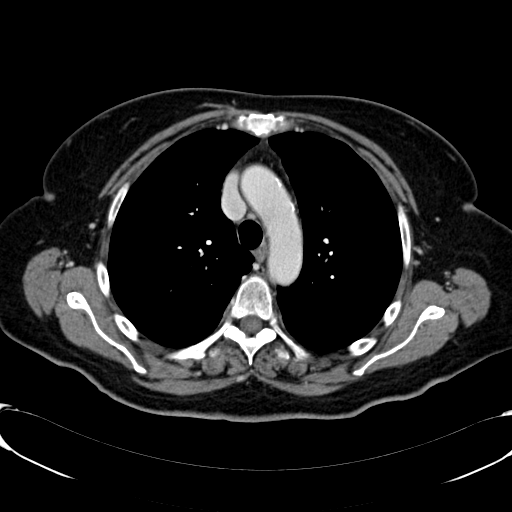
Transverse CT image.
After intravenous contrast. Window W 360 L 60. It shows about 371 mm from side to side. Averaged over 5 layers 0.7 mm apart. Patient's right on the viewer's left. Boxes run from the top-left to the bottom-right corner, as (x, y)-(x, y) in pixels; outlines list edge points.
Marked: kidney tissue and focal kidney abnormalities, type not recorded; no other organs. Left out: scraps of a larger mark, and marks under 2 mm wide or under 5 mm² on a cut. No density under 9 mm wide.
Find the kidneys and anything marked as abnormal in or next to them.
This slice is roughly 16 cm above the level of the kidneys and shows no kidney.